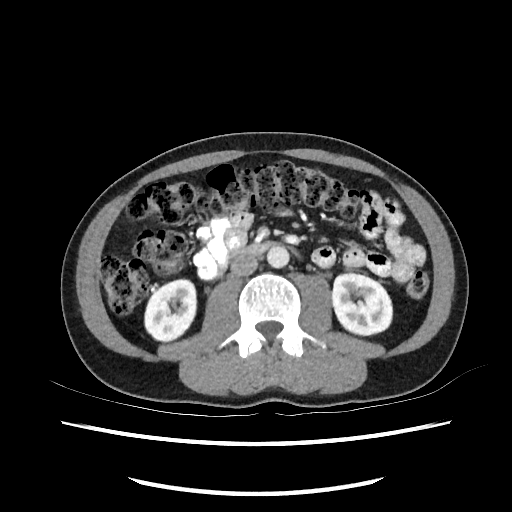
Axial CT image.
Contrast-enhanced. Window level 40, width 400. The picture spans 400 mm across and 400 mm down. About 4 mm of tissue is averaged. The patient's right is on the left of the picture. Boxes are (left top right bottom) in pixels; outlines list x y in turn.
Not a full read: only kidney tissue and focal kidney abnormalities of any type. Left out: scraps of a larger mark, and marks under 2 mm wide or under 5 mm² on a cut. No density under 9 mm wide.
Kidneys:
Right kidney tissue: outline (182 279 191 281 195 287 197 305 196 315 190 327 183 335 172 341 158 341 154 339 148 331 146 326 146 311 154 295 158 291 169 286 166 284), at the level of its lower third. Left kidney tissue: outline (346 273 356 273 370 277 378 281 385 288 389 296 392 308 391 321 387 328 370 336 361 336 349 332 340 323 335 313 332 292 335 278 339 275), cut through its lower third.
No focal abnormality is marked in either kidney on this image.